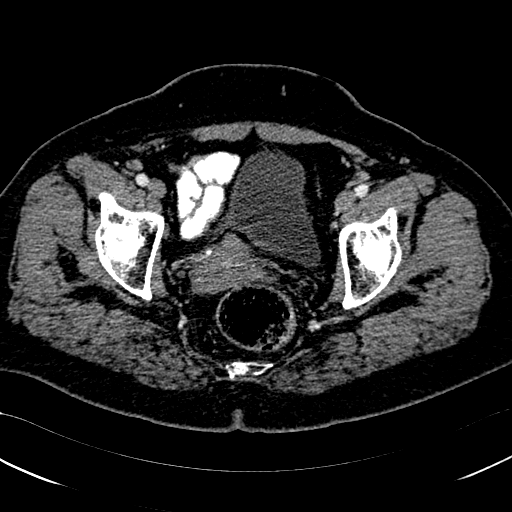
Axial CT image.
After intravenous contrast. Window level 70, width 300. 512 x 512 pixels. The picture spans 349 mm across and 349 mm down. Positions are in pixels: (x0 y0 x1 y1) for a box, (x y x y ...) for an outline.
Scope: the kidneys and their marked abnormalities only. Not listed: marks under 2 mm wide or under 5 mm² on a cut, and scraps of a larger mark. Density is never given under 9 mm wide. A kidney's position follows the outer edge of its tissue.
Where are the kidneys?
The slice lies below the level of the kidneys, by roughly 14 cm; no kidney tissue is cut.
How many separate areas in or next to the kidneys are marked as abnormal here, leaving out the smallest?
None.